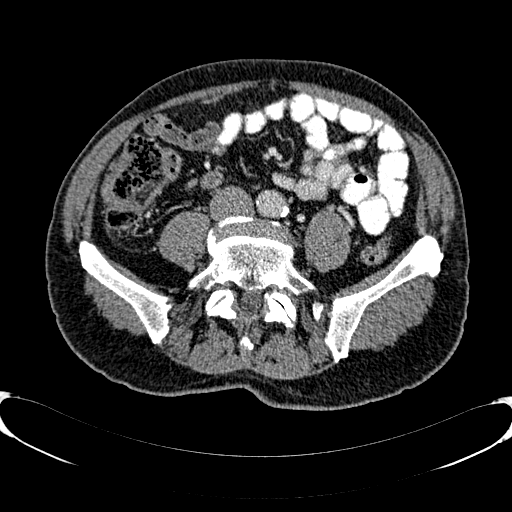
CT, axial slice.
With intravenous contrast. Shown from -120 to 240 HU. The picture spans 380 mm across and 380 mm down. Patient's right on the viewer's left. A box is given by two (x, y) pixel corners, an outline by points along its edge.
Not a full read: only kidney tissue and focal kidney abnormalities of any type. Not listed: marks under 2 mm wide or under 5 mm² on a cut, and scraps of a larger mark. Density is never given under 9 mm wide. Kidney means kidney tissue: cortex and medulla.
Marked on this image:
This slice is roughly 3 cm below the level of the kidneys and shows no kidney.